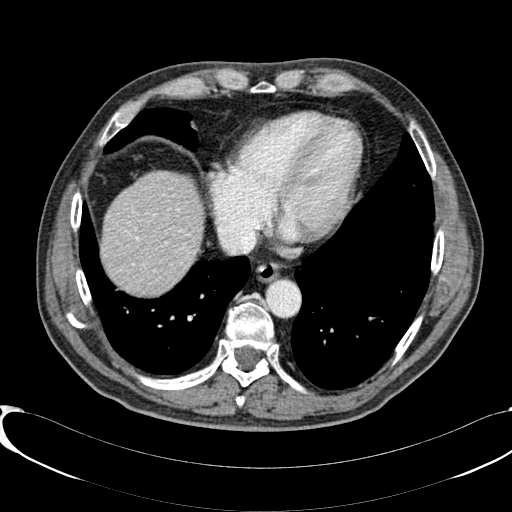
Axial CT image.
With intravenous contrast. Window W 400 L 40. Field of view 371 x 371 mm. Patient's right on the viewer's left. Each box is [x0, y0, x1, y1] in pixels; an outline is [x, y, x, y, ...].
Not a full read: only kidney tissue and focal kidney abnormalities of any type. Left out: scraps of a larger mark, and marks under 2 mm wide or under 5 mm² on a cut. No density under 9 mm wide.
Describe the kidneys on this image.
The slice lies above the level of the kidneys, by about 8 cm; no kidney tissue is cut.